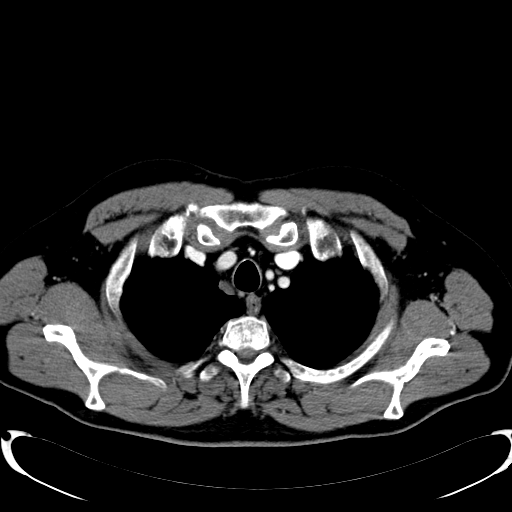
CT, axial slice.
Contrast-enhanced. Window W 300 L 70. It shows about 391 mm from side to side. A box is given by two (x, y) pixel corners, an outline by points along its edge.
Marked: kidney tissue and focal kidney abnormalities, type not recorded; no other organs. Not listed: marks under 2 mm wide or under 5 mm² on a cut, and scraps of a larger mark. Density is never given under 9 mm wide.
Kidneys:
No kidney is on this slice, which lies roughly 28 cm above the level of the kidney.